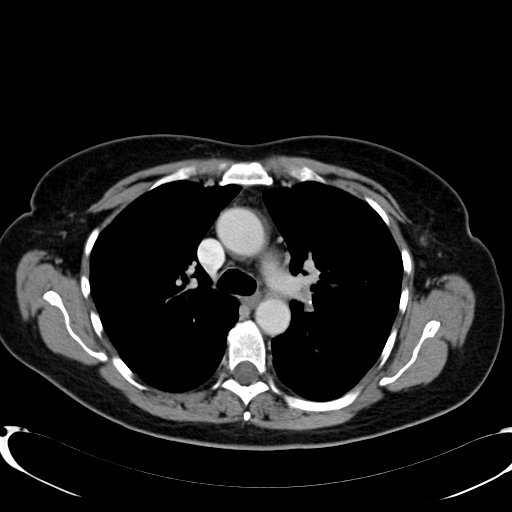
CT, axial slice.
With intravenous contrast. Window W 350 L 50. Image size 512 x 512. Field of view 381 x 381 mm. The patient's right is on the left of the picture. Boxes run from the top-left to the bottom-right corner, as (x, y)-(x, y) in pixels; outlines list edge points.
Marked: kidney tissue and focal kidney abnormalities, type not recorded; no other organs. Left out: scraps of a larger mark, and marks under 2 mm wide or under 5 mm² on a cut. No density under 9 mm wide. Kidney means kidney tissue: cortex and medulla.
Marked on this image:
No kidney is on this slice, which lies about 17 cm above the level of the kidneys.